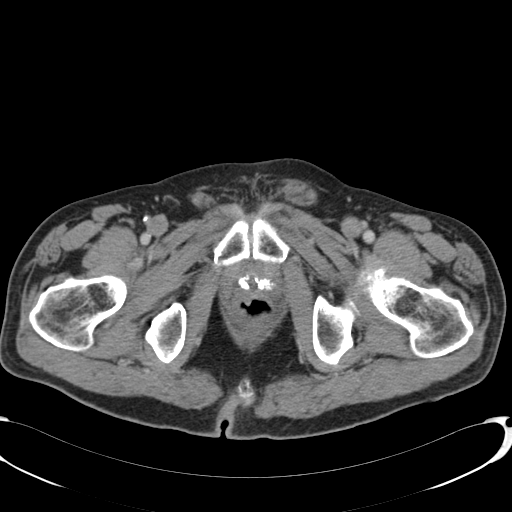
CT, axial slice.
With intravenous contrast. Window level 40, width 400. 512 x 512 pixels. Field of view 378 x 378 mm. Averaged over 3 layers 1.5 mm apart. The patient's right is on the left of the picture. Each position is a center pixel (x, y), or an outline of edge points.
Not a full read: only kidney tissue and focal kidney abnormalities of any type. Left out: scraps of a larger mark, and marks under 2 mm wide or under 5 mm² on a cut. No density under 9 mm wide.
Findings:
No kidney is on this slice, which lies about 17 cm below the level of the kidneys.